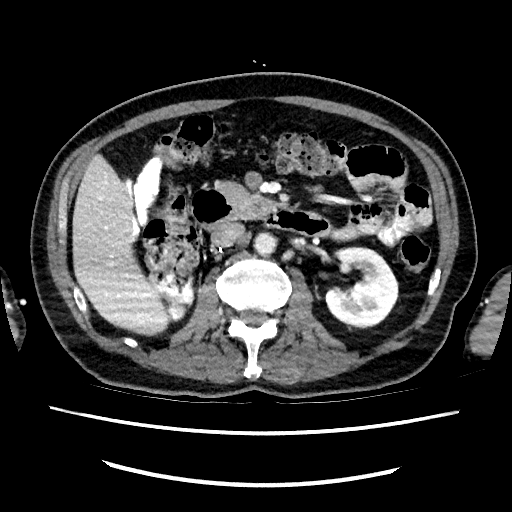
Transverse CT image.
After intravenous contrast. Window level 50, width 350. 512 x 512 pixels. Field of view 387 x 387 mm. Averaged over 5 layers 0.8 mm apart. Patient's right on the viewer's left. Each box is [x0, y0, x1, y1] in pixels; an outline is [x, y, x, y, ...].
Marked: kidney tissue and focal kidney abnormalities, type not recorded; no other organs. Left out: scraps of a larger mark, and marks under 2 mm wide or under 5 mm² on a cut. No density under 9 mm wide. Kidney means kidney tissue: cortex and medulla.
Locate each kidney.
There is no right kidney. Left kidney tissue: [323, 245, 400, 329].
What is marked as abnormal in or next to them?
No focal abnormality is recorded in the left kidney on this cut.